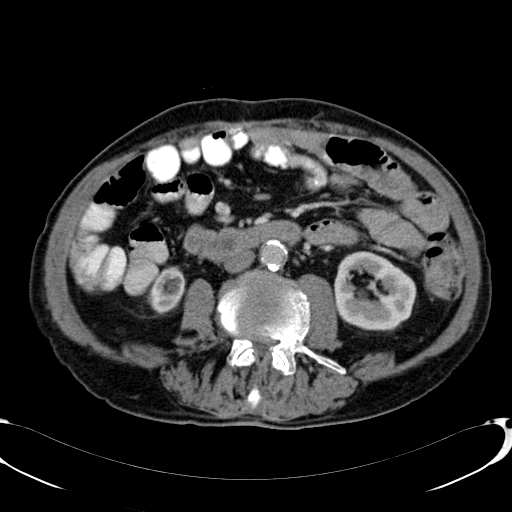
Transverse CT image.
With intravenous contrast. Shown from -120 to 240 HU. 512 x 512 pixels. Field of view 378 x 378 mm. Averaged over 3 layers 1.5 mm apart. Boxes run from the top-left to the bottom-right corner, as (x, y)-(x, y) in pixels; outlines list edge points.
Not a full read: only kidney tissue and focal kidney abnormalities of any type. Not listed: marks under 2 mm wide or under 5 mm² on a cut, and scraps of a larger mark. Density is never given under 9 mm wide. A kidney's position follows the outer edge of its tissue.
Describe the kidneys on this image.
Right kidney (147, 266)-(188, 316); the slice crosses its lower pole. Left kidney (333, 250)-(418, 332).
The left kidney shows no marked focal lesion here.